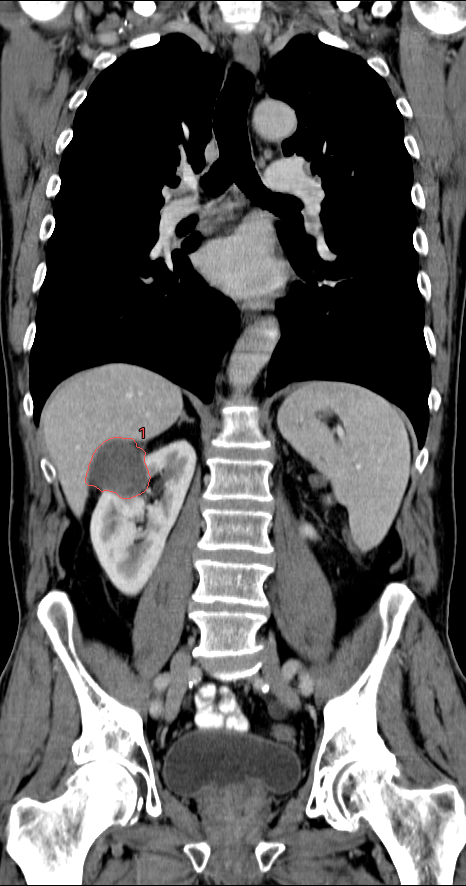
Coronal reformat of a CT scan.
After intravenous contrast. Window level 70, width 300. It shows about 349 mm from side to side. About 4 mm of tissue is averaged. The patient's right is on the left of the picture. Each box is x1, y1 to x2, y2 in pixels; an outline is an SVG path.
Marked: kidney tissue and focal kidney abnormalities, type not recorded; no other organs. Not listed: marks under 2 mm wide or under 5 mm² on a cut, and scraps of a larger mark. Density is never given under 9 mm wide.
Right kidney tissue: outline M175 439H186L187 442L194 449L196 455L194 474L186 492L182 506L166 538L163 551L160 555L154 571L146 584L136 595H126L120 591L111 581L104 571L96 555L90 532L92 515L103 493L102 490L104 489L114 490L124 497H129L137 493H141L145 496L146 503L148 505L153 503L160 496L163 491L160 489V486L163 484V478L158 474L148 476L143 463V458L146 455L153 454L160 447L171 443Z. Left kidney tissue: x1=300 y1=522 x2=319 y2=540.
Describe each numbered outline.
1. Focal abnormality of the right kidney, lateral upper pole, 48 x 45 mm, about 35 HU inside, hypodense to the adjacent parenchyma (130 HU).